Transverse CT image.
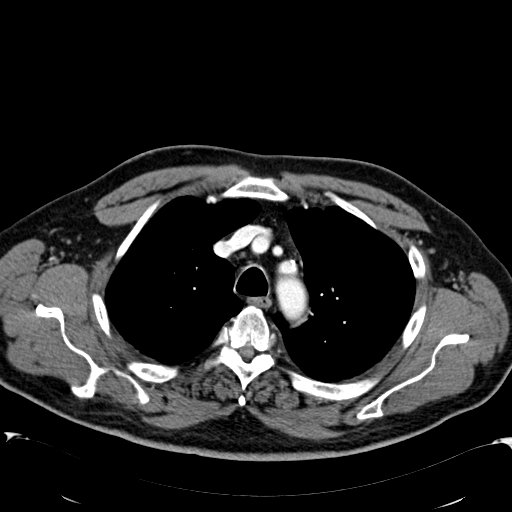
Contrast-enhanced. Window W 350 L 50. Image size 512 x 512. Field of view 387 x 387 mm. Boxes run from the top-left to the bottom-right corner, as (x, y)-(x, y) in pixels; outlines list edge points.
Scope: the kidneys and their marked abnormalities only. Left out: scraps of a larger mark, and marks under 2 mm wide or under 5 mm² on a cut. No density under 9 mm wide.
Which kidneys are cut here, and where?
The slice lies above the level of the kidneys, by roughly 20 cm; no kidney tissue is cut.
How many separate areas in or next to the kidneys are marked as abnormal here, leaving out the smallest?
None.